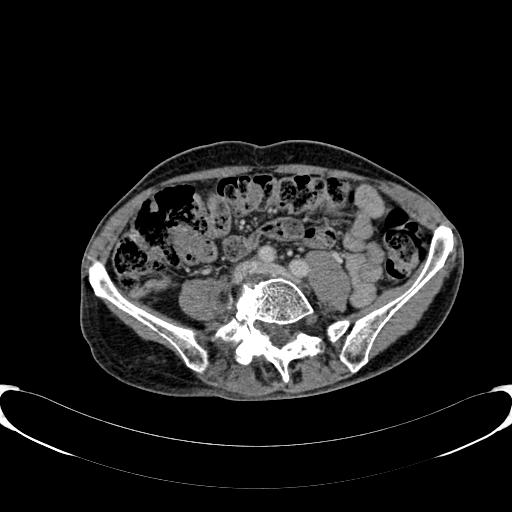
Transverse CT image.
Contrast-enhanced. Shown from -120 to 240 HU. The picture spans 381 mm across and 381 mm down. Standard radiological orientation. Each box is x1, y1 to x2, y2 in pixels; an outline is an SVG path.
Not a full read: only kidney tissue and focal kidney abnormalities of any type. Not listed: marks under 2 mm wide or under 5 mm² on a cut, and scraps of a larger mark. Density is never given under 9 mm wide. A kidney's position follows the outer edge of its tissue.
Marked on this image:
This slice is less than 3 cm below the level of the kidneys and shows no kidney.